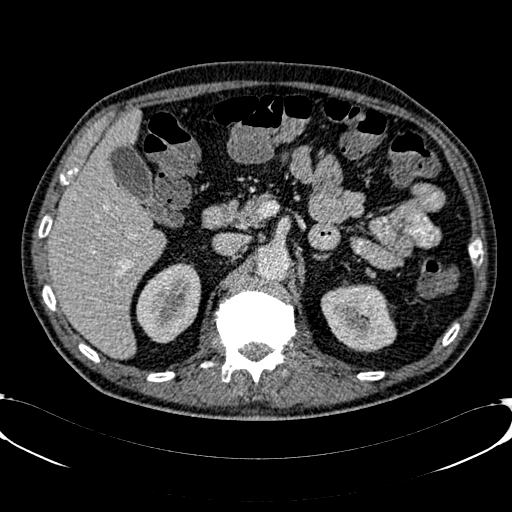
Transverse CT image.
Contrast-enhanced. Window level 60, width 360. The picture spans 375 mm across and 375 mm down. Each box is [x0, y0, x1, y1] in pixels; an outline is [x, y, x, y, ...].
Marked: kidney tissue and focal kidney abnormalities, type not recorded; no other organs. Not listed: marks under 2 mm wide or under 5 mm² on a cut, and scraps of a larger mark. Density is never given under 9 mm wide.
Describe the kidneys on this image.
Right kidney [136, 262, 203, 345]; the slice crosses its upper third. Left kidney [319, 284, 397, 354], at the level of its upper third.
No focal abnormality is recorded in either kidney on this cut.